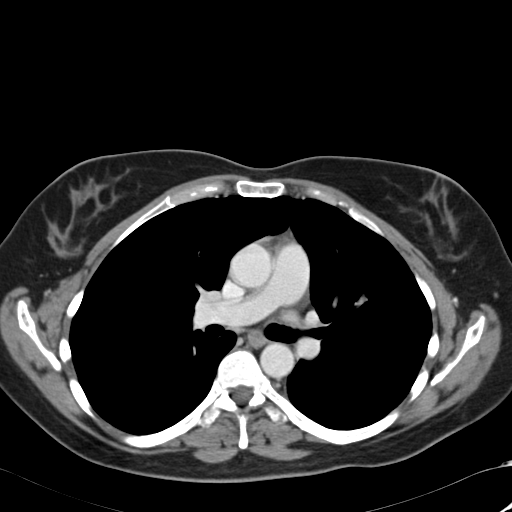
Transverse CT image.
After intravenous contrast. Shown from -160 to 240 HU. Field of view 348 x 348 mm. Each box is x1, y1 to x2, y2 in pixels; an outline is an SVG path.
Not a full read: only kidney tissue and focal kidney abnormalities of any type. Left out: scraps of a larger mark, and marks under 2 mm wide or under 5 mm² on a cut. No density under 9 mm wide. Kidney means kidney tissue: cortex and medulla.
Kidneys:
The slice lies above the level of the kidneys, by roughly 14 cm; no kidney tissue is cut.